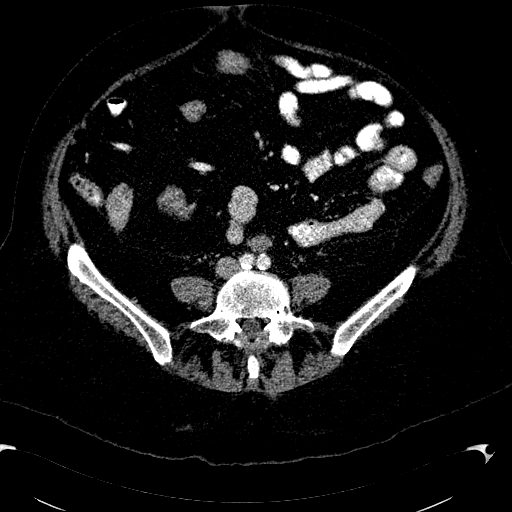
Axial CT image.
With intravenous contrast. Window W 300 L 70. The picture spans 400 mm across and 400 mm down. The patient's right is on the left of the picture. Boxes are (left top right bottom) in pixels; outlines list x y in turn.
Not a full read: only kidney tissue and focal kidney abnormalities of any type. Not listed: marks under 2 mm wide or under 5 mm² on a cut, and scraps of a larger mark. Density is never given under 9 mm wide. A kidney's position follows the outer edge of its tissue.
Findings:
No kidney is on this slice, which lies about 3 cm below the level of the kidneys.